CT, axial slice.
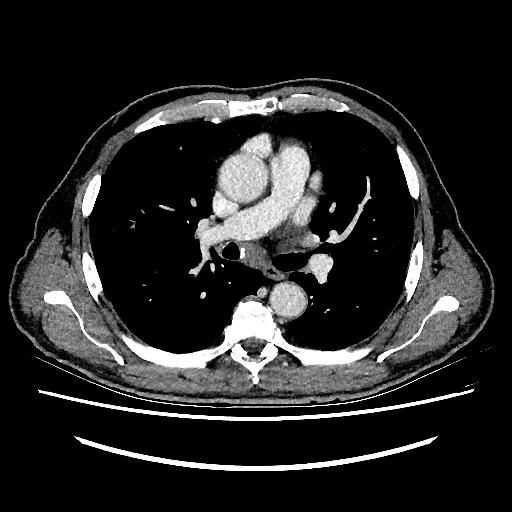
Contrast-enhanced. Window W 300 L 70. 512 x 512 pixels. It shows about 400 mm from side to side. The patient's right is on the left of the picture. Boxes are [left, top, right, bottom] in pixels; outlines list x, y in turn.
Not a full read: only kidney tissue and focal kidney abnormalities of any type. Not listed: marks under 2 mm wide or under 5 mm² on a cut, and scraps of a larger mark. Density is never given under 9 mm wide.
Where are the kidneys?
This slice is roughly 12 cm above the level of the kidneys and shows no kidney.
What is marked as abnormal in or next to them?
None.